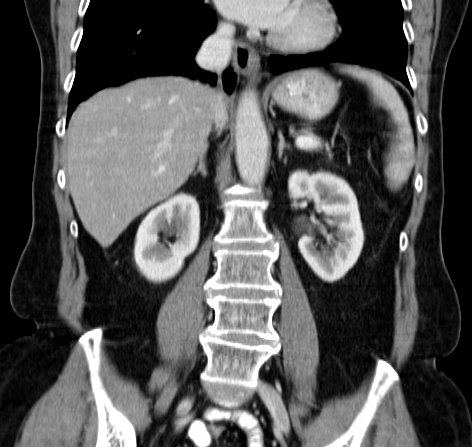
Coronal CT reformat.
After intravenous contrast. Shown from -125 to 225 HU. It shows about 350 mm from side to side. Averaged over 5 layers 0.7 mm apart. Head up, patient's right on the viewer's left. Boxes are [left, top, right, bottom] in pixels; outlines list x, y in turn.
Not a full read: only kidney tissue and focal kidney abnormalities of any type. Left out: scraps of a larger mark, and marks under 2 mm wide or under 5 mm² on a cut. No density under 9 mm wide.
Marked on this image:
Right kidney tissue: outline [180, 190, 191, 192, 199, 207, 198, 243, 195, 246, 196, 248, 184, 260, 182, 267, 176, 274, 172, 277, 157, 281, 142, 274, 135, 262, 135, 244, 136, 237, 138, 234, 138, 228, 152, 208]. Left kidney tissue: outline [296, 171, 306, 171, 309, 173, 326, 171, 335, 174, 343, 178, 348, 183, 357, 199, 359, 215, 361, 218, 361, 223, 364, 231, 361, 253, 354, 266, 341, 279, 334, 283, 328, 283, 324, 281, 312, 270, 300, 252, 299, 240, 302, 235, 310, 234, 314, 238, 317, 248, 319, 250, 329, 251, 335, 245, 336, 231, 338, 228, 333, 222, 327, 218, 320, 207, 317, 205, 318, 204, 311, 198, 302, 198, 295, 201, 290, 197, 289, 178].